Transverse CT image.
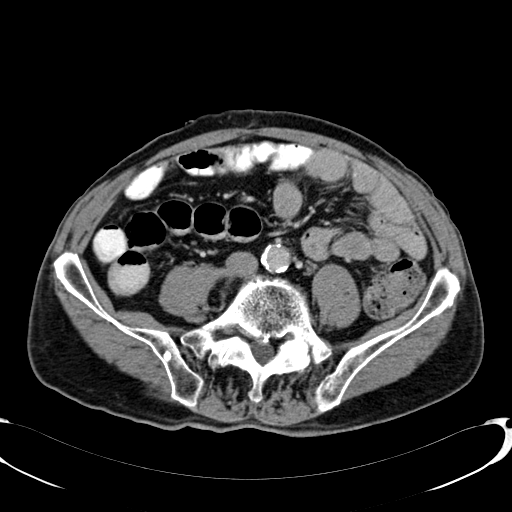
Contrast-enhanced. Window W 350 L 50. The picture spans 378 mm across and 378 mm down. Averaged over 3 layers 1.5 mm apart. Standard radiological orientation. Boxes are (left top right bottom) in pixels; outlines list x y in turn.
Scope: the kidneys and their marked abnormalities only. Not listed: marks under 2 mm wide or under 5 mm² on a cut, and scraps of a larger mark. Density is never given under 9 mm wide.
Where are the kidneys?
No kidney is on this slice, which lies less than 3 cm below the level of the kidneys.
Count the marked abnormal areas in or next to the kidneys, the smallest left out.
None.